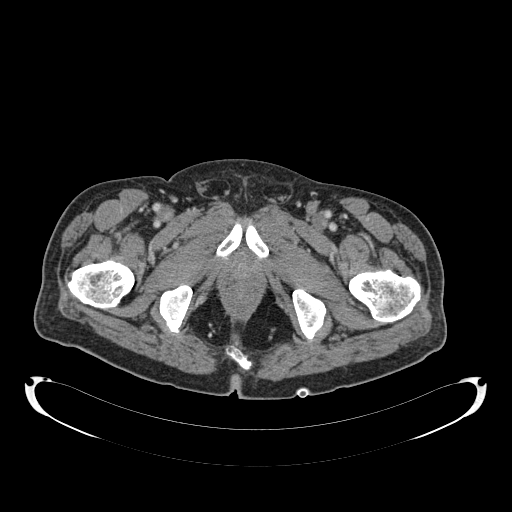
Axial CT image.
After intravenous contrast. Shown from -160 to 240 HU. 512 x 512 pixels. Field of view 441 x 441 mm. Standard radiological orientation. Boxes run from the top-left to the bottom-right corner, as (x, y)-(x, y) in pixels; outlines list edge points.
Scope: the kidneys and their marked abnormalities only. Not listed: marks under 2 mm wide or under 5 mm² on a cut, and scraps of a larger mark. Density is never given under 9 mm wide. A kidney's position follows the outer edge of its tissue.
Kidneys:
The slice lies below the level of the kidneys, by about 15 cm; no kidney tissue is cut.